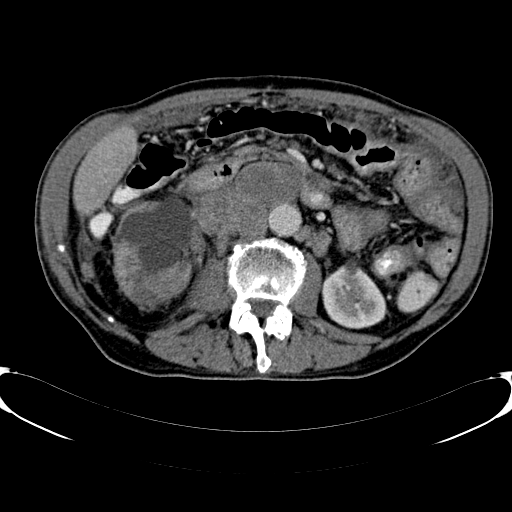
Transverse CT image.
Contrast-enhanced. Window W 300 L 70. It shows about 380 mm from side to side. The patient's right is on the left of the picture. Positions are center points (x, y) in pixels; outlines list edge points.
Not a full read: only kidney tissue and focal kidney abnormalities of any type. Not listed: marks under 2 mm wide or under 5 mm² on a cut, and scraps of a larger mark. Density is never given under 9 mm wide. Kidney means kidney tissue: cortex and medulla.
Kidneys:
Right kidney tissue: outline (143, 201) (155, 203) (150, 214) (148, 215) (147, 222) (142, 217) (139, 216) (133, 218) (132, 220) (126, 221) (121, 226) (121, 231) (124, 239) (126, 241) (129, 241) (129, 245) (133, 248) (137, 256) (139, 257) (141, 263) (152, 274) (162, 272) (167, 268) (171, 267) (177, 261) (181, 260) (190, 261) (191, 265) (190, 279) (186, 287) (164, 303) (158, 305) (141, 305) (129, 299) (119, 286) (117, 273) (115, 271) (116, 264) (114, 260) (114, 243) (116, 242) (114, 241) (114, 237) (117, 230) (117, 226) (120, 224) (121, 216) (129, 207) (134, 206) (136, 203). Left kidney tissue: outline (344, 266) (350, 273) (354, 273) (358, 268) (371, 278) (380, 289) (387, 307) (387, 312) (384, 319) (381, 322) (373, 326) (363, 327) (361, 329) (351, 329) (349, 327) (339, 325) (330, 318) (323, 305) (323, 283) (329, 275) (333, 274) (335, 271); the slice crosses its lower third.
| Finding | Site and notes | Size | Density | Location |
|---|---|---|---|---|
| lesion, right kidney | only its edge is cut here | - | - | center (119, 241) |
| lesion, right kidney | seen only at its margin on this cut | - | - | center (146, 295) |
| lesion, left kidney | seen only at its margin on this cut | - | - | center (351, 266) |